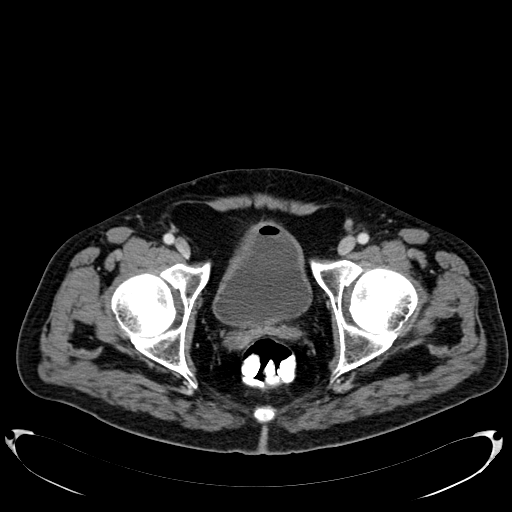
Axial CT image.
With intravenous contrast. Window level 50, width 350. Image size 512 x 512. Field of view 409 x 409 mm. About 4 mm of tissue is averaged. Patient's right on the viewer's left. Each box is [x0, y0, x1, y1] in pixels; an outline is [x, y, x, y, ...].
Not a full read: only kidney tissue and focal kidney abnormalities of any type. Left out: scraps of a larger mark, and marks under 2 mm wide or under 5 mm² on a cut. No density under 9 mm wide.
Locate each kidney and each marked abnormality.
The slice lies below the level of the kidneys, by about 18 cm; no kidney tissue is cut.